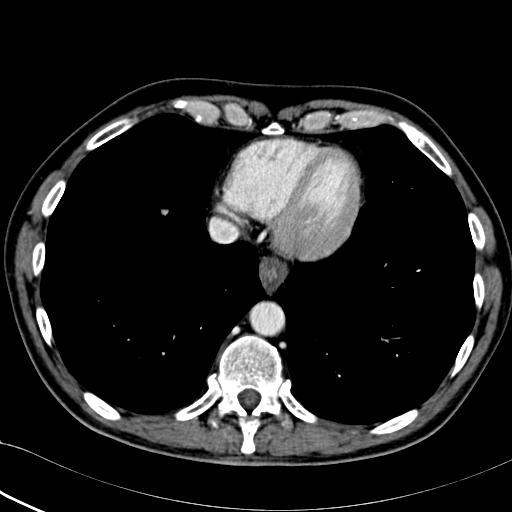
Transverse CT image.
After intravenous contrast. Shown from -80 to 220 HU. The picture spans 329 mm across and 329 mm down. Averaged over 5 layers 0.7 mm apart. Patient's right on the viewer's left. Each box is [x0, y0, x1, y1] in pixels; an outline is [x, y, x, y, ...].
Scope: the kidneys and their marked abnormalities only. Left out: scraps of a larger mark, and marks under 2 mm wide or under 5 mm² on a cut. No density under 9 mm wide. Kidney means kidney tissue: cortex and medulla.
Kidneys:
No kidney is on this slice, which lies roughly 6 cm above the level of the kidney.